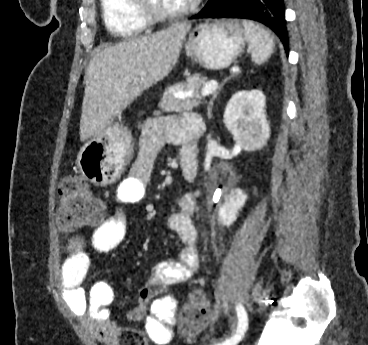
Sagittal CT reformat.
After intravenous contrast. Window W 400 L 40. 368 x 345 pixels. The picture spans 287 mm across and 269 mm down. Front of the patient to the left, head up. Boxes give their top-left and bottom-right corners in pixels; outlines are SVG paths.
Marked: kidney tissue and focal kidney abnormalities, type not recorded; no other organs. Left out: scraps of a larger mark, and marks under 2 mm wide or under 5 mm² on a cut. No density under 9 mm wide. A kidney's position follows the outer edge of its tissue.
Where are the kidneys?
Left kidney tissue: in two parts, outline M235 188L241 189L247 197L234 222L230 226L221 227L218 225V217L220 215L218 211L221 210L220 204L221 202L225 201L229 197L233 189Z and outline M253 89L260 90L265 96V113L268 121V127L270 129V136L268 138L266 145L261 149L257 150L244 149L238 143H235L233 137L227 130L224 123L225 109L233 95L241 90Z.
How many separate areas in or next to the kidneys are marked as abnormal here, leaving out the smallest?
None.
The left kidney shows no marked lesion here.